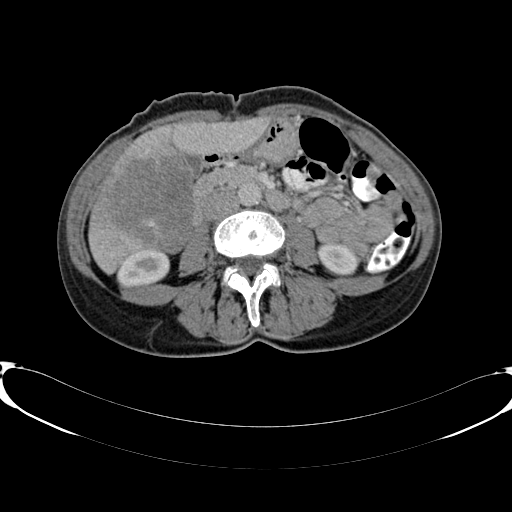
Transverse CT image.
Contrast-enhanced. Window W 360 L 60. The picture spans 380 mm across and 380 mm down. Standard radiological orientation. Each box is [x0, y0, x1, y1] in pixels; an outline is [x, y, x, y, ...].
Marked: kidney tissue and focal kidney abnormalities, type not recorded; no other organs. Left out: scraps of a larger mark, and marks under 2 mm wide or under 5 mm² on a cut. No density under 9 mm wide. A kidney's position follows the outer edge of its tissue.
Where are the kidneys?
Right kidney tissue: outline [145, 251, 158, 251, 164, 253, 168, 257, 170, 262, 170, 269, 168, 274, 159, 282, 146, 284, 138, 287, 128, 287, 119, 284, 118, 274, 121, 267, 131, 256, 139, 252]; the slice crosses its lower pole. Left kidney tissue: outline [327, 243, 342, 245, 343, 247, 350, 249, 354, 253, 358, 263, 356, 272, 354, 274, 348, 276, 337, 275, 329, 271, 322, 264, 321, 260, 319, 259, 318, 249, 322, 244]; the slice crosses its lower pole.
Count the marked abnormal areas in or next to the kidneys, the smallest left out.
None.
No focal abnormality is marked in either kidney on this image.